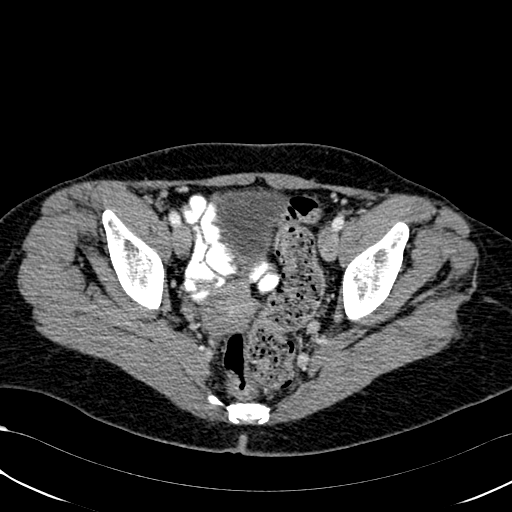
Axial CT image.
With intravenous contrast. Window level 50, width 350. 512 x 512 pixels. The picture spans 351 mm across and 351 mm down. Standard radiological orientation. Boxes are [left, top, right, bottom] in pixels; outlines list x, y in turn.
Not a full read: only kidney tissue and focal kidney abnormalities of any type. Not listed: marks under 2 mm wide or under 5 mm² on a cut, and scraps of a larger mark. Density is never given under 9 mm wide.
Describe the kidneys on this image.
This slice is roughly 14 cm below the level of the kidneys and shows no kidney.